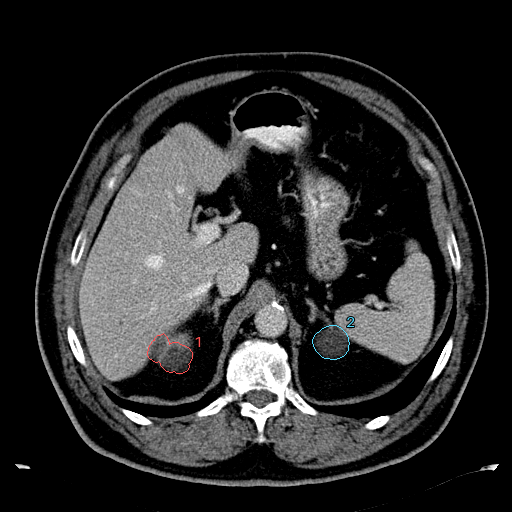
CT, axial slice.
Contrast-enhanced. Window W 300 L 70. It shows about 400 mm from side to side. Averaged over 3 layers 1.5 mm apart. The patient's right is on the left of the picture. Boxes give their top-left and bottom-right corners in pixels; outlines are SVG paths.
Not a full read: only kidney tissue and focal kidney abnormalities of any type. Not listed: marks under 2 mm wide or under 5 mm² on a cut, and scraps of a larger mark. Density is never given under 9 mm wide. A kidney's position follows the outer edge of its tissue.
On the right, this cut meets only the focal lesion; it joins the kidney tissue on other slices. On the left, this cut meets only the focal lesion; it joins the kidney tissue on other slices.
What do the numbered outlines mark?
1. 34 by 27 mm focal lesion of the right kidney, about 15 HU inside.
2. The left kidney has a focal lesion of 27 by 25 mm, attenuation near 0 HU, near water density.